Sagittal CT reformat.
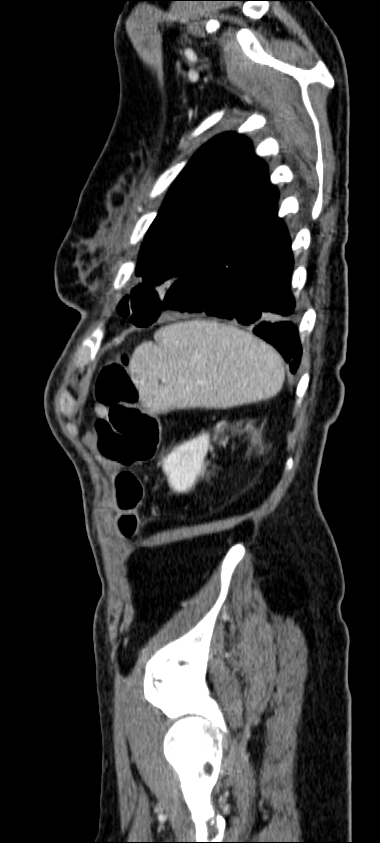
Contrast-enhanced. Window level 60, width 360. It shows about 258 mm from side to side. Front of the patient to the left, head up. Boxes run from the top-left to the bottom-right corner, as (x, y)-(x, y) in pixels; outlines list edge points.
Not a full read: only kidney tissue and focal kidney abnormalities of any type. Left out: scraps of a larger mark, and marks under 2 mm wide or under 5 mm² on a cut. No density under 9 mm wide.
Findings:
Left kidney tissue: (163, 433)-(211, 496).
| Finding and side | Description | Size on this cut | Attenuation | Position |
|---|---|---|---|---|
| abnormality, left kidney | seen only at its margin on this cut | - | - | (238, 422)-(262, 435) |
| abnormality, left kidney | on this cut it lies apart from the kidney tissue, which it reaches on other slices | 14 x 3 mm | - | (245, 437)-(268, 444) |
| abnormality, left kidney | on this cut it lies apart from the kidney tissue, which it reaches on other slices | 8 x 5 mm | - | (257, 444)-(271, 452) |